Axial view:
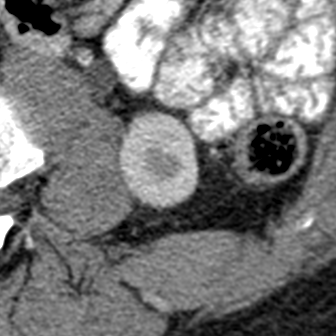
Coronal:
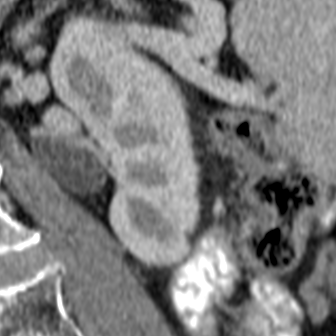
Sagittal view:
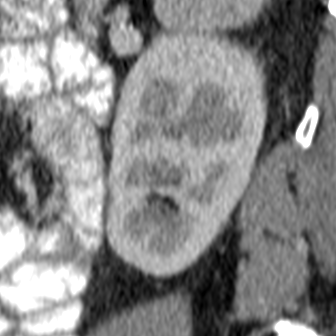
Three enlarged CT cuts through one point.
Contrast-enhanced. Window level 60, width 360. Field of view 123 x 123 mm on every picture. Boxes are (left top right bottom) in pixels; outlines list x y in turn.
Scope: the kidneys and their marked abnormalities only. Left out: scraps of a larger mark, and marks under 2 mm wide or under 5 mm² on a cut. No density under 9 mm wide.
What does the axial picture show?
Left kidney (119 109 201 212), at the level of its lower pole.
No focal abnormality is marked in the left kidney on this image.
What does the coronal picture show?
Left kidney (48 14 204 271).
No focal abnormality is recorded in the left kidney on this cut.
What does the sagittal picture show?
Left kidney tissue: (103 30 270 282).
No focal abnormality is marked in the left kidney on this image.